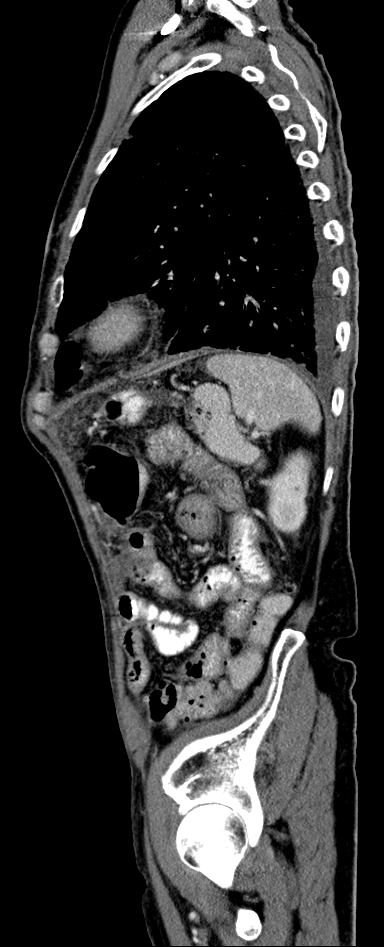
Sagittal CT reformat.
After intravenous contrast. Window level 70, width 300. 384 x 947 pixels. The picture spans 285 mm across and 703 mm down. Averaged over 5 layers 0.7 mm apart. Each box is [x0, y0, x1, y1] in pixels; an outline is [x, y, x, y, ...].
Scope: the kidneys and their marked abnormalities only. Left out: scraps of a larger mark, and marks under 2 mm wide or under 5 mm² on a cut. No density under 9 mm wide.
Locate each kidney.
Left kidney tissue: outline [294, 456, 305, 456, 308, 462, 309, 484, 308, 496, 306, 500, 307, 513, 301, 528, 292, 534, 287, 534, 279, 530, 270, 519, 268, 513, 268, 481, 282, 468, 286, 467, 288, 465, 288, 459].
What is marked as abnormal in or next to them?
None to list on this cut.